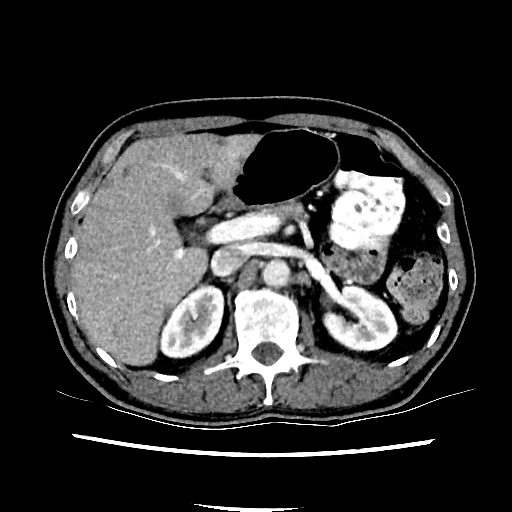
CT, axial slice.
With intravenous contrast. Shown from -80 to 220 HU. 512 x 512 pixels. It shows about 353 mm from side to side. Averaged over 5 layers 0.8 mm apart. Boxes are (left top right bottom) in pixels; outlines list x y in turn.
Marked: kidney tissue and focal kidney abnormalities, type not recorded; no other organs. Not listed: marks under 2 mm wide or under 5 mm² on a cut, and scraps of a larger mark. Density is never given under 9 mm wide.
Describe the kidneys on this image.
Right kidney (159 284 226 359), at the level of its upper third. Left kidney tissue: (321 284 400 353), at the level of its middle third.
No abnormality is recorded in either kidney on this cut.